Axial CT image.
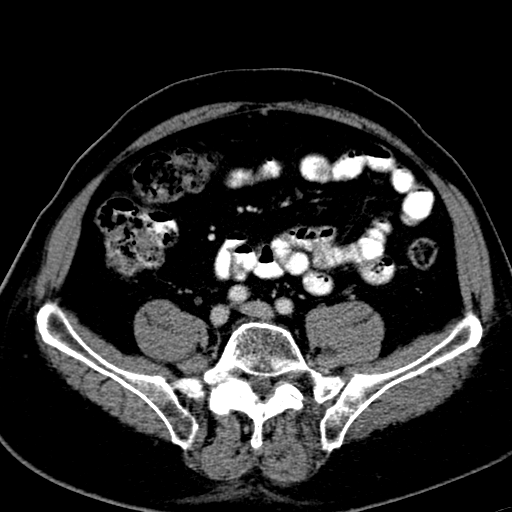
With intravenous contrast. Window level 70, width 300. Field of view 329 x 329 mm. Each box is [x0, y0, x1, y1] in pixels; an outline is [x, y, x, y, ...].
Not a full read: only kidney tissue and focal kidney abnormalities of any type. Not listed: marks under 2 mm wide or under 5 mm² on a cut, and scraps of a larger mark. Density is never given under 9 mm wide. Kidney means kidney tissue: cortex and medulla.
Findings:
No kidney is on this slice, which lies roughly 4 cm below the level of the kidneys.